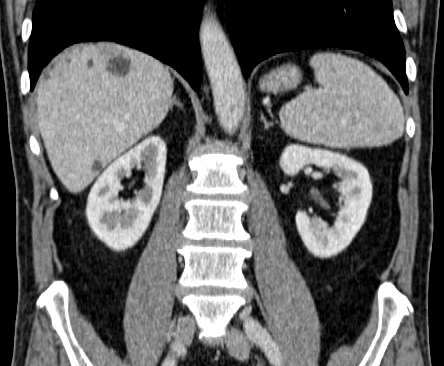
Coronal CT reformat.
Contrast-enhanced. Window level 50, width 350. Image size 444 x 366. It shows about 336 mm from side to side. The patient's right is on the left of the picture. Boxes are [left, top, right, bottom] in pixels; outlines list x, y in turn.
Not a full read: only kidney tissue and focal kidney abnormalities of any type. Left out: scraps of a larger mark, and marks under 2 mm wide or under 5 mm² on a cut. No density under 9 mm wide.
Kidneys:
The right renal parenchyma is at [84, 133, 169, 253]. Left kidney [278, 143, 375, 261].